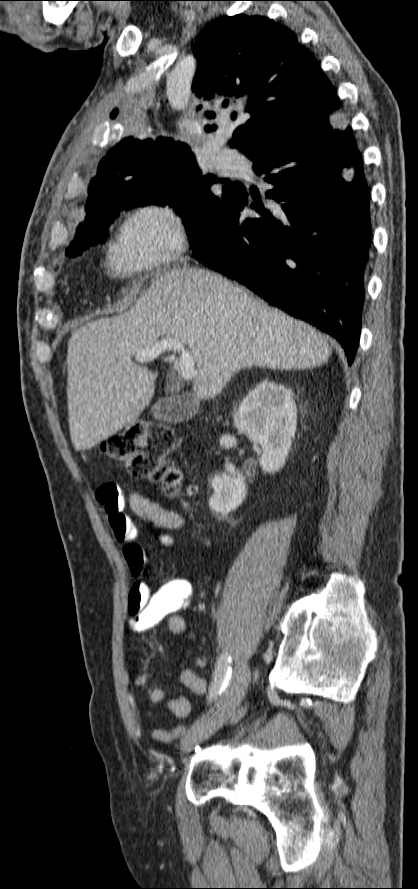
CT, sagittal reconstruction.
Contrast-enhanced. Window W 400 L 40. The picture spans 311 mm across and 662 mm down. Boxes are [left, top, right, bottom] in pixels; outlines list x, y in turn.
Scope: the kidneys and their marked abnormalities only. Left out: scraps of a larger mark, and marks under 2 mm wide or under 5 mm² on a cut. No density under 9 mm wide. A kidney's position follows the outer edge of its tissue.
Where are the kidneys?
Right kidney tissue: in two parts, outline [217, 472, 228, 472, 230, 474, 234, 474, 236, 478, 242, 476, 243, 480, 247, 484, 245, 487, 247, 493, 242, 503, 236, 510, 234, 510, 230, 514, 214, 514, 209, 506, 213, 493, 211, 478] and outline [262, 381, 276, 381, 278, 385, 283, 385, 290, 389, 293, 393, 292, 400, 295, 403, 298, 414, 295, 437, 287, 457, 286, 465, 278, 472, 275, 472, 273, 474, 269, 472, 265, 472, 260, 466, 260, 458, 262, 454, 261, 449, 254, 445, 253, 442, 243, 433, 236, 429, 234, 421, 234, 413, 242, 402, 245, 395, 259, 385].
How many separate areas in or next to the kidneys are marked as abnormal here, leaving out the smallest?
None.
The right kidney shows no marked lesion here.